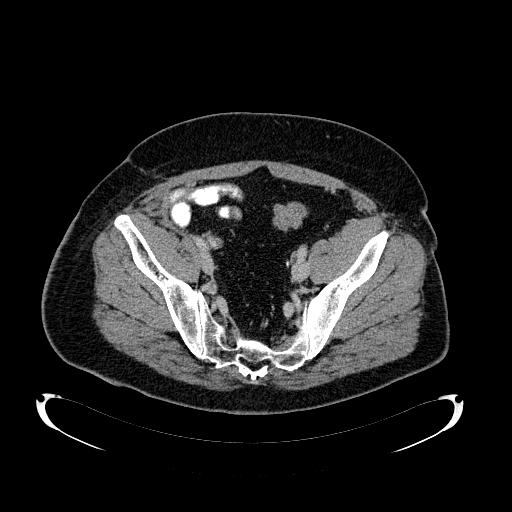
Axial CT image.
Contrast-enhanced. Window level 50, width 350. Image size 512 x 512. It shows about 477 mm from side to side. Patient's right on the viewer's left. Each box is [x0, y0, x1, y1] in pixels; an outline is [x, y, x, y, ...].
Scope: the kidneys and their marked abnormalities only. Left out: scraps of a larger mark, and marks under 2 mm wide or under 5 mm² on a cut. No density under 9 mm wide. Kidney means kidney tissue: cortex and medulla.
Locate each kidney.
The slice lies below the level of the kidneys, by roughly 14 cm; no kidney tissue is cut.
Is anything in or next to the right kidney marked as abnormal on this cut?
No.
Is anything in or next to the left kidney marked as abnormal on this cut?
No.